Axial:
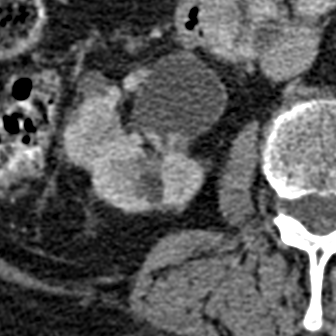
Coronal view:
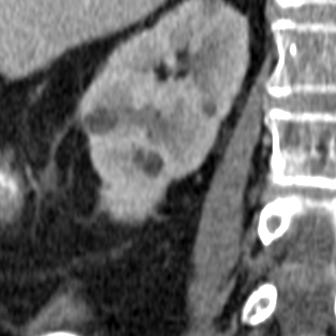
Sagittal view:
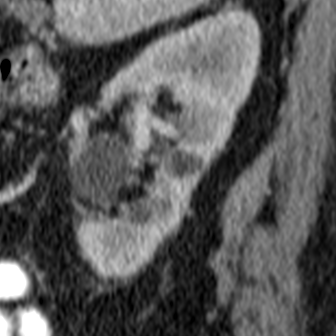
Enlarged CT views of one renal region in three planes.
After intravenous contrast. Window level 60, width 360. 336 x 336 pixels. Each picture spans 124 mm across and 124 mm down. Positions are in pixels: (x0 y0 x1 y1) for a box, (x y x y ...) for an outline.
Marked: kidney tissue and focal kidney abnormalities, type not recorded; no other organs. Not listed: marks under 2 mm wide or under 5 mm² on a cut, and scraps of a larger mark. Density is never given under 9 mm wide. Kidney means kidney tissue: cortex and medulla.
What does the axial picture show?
Right kidney tissue: outline (112 86 118 86 123 96 114 111 114 122 112 124 116 129 123 133 125 138 131 140 134 145 146 155 156 155 163 151 179 151 201 165 203 169 203 181 199 186 199 190 190 201 184 203 178 208 157 208 146 212 141 212 139 210 128 210 126 208 117 208 97 194 94 188 94 176 83 167 75 164 68 155 67 150 66 151 64 159 64 130 66 128 66 123 73 113 73 110 90 99 102 96), at the level of its mid portion.
Abnormality of the right kidney, anterior part, 16 by 10 mm, outline (92 70 97 70 103 73 107 77 109 77 114 82 114 85 103 96 98 97 96 99 91 99 83 105 77 105 73 101 73 95 75 92 75 86 77 84 77 80 82 75); average density 25 HU, lower than the kidney tissue beside it (about 105 HU).
Abnormality of the right kidney, posteromedial part, 13 by 12 mm, outline (149 171 160 171 164 178 164 186 162 188 162 203 147 203 141 197 137 197 134 194 136 188 136 184 138 182 138 178 143 173 147 173); about -5 HU inside, hypodense to the adjacent parenchyma (90 HU).
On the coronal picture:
Right kidney tissue: outline (183 0 201 0 202 9 208 15 213 14 218 9 218 5 221 0 228 0 247 22 249 33 248 63 242 78 238 95 229 108 209 146 204 159 197 169 185 182 175 183 168 189 166 193 167 197 154 209 150 218 116 219 105 208 99 194 94 164 85 134 108 133 116 126 119 118 115 111 108 105 96 106 86 114 81 115 83 99 108 57 124 41 135 33 156 22 172 8 178 6).
- 14 by 11 mm abnormality of the right kidney, lateral mid portion, outline (97 105 112 106 119 116 119 122 117 126 107 134 88 134 81 127 81 119 83 115).
- The right kidney has an abnormality of 13 by 9 mm, outline (136 150 149 150 157 154 160 154 164 159 164 172 157 178 153 178 150 175 144 174 140 171 137 168 133 157 133 154).
- 8 by 7 mm abnormality of the right kidney, medial part, at (197 99 222 119).
- Right renal abnormality, at (199 0 222 17); cut off by the picture's edge.
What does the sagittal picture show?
Right kidney tissue: outline (228 5 241 8 252 15 260 31 260 64 252 79 249 96 239 106 234 116 232 128 228 136 215 160 207 169 203 166 201 156 198 154 190 154 184 150 174 150 171 152 171 164 176 176 191 176 202 171 204 172 201 183 191 192 193 200 189 205 185 218 175 234 162 243 154 257 137 274 126 279 103 279 96 274 92 266 85 258 81 249 78 230 87 217 113 215 117 212 121 203 142 193 145 183 154 170 157 158 175 127 177 120 177 111 173 96 170 93 166 92 158 94 148 101 141 99 133 93 123 93 119 96 110 97 107 95 110 82 120 73 124 66 128 65 134 57 137 56 143 49 147 48 154 40 158 39 167 32 176 31 186 24 193 24 202 17 212 15 220 8).
- Abnormality of the right kidney, 8 by 7 mm, at (127 204 150 225).
- Abnormality of the right kidney, at (160 201 172 213); under 5 mm on this cut.
- 13 by 11 mm abnormality of the right kidney, mid portion, outline (173 150 185 150 191 154 201 155 203 160 202 171 192 176 186 175 182 175 179 177 175 176 172 169 170 159 171 151).
- Right renal abnormality, at (207 0 222 9); cut off by the picture's edge.
The abnormality at (132 169 166 205) (axial), (131 148 166 180) (coronal) and (168 148 205 179) (sagittal) is one and the same: right kidney, posteromedial mid portion, transverse 11 mm, AP 12 mm, craniocaudal 10 mm.